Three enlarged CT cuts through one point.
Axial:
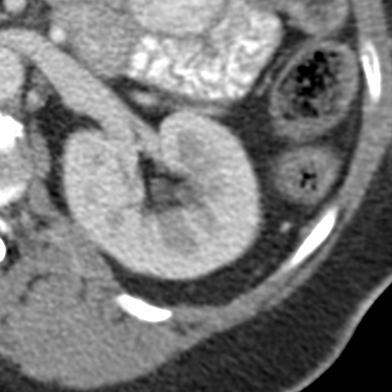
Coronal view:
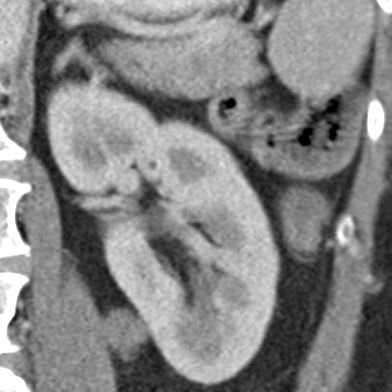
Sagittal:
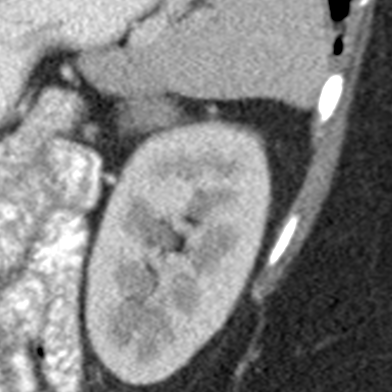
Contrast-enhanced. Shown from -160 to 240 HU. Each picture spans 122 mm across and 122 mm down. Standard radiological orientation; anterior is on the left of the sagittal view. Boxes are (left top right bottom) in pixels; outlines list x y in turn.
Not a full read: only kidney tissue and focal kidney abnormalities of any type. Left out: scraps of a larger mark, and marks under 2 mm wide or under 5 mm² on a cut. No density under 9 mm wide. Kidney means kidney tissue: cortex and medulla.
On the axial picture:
Left kidney tissue: (57 105 264 284).
No abnormality is recorded in the left kidney on this cut.
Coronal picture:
Left kidney tissue: (44 80 284 391).
No focal abnormality is marked in the left kidney on this image.
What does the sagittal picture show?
Left kidney (81 117 275 391).
No focal abnormality is marked in the left kidney on this image.